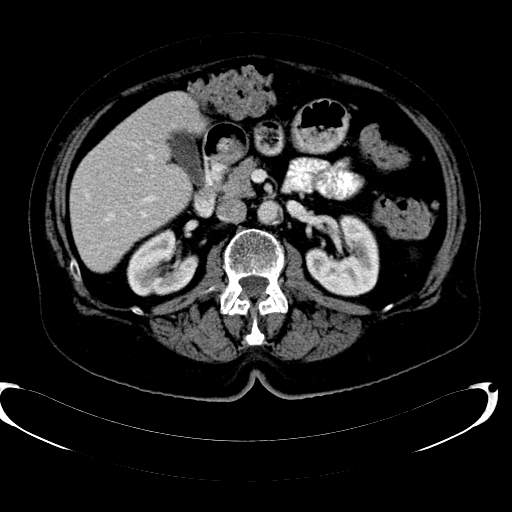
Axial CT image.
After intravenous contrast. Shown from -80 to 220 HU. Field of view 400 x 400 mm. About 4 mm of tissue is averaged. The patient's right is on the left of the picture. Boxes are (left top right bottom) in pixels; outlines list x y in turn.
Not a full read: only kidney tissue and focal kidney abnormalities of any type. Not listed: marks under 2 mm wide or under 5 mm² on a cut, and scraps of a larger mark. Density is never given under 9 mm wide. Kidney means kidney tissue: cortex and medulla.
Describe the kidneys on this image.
The right renal parenchyma is at (126 228 199 298). Left kidney (304 214 381 298), cut through its interpolar region.
No focal lesion is recorded in either kidney on this cut.